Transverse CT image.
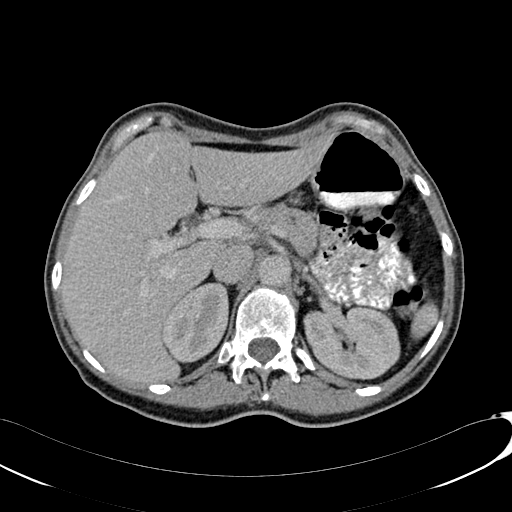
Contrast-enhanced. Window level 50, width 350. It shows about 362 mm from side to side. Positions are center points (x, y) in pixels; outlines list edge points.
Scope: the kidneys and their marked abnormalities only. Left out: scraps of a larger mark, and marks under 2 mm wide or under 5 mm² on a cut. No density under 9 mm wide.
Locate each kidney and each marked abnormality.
Right kidney tissue: outline (207, 284) (219, 284) (227, 290) (229, 299) (228, 324) (221, 339) (207, 354) (200, 357) (200, 360) (194, 362) (182, 362) (175, 358) (171, 353) (164, 339) (163, 328) (176, 305) (186, 295), cut through its upper pole. Left kidney tissue: outline (352, 308) (371, 308) (372, 310) (379, 311) (380, 313) (385, 314) (395, 325) (400, 344) (399, 358) (393, 364) (392, 368) (388, 372) (384, 373) (378, 378) (348, 378) (347, 376) (339, 375) (338, 373) (325, 368) (315, 358) (313, 349) (311, 348) (310, 340) (307, 337) (306, 329) (304, 328) (303, 324) (304, 317) (310, 311) (321, 311) (322, 313) (328, 315) (328, 319) (330, 320) (332, 325) (332, 329) (334, 330) (334, 333) (340, 342) (342, 348) (345, 351) (354, 351) (356, 347) (356, 339) (354, 338) (354, 336) (348, 328) (347, 320) (348, 311), cut through its interpolar region.
No focal abnormality is marked in either kidney on this image.